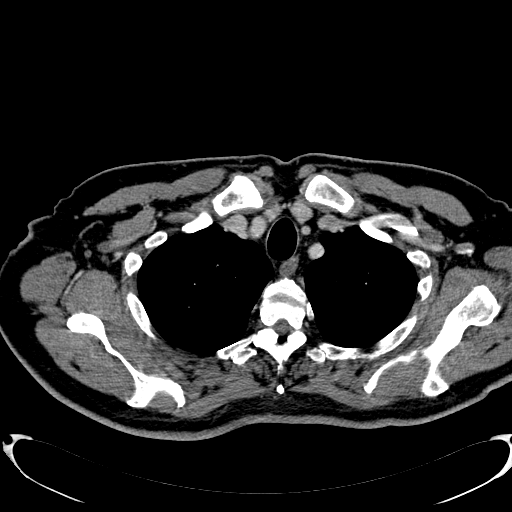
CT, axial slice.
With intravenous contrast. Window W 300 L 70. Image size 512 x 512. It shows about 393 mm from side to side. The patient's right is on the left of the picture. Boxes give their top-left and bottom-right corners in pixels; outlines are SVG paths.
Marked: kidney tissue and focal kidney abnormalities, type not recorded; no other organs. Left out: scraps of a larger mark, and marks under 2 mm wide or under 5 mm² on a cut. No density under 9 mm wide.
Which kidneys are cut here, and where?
No kidney is on this slice, which lies about 26 cm above the level of the kidneys.
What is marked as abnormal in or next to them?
None.